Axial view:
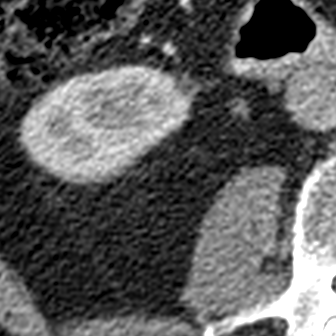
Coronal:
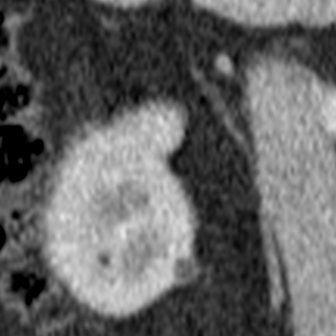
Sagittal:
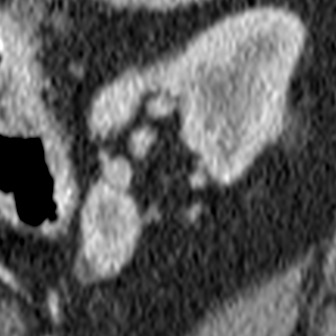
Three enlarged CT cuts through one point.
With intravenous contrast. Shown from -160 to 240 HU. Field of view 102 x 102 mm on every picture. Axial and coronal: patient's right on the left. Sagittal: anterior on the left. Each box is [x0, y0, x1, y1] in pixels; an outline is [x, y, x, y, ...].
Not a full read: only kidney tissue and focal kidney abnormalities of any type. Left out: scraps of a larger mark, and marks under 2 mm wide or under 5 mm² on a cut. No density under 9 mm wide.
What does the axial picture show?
Right kidney tissue: outline [128, 64, 139, 64, 149, 70, 160, 71, 170, 77, 175, 77, 179, 93, 191, 99, 191, 110, 185, 123, 175, 132, 168, 133, 156, 145, 147, 148, 141, 157, 125, 173, 119, 176, 110, 176, 107, 179, 90, 179, 80, 182, 40, 167, 33, 160, 33, 155, 24, 142, 23, 126, 30, 112, 42, 100, 46, 92, 51, 87, 59, 86, 74, 77, 79, 77, 83, 74, 93, 74, 103, 70, 118, 70], cut through its lower pole.
[{"finding": "focal lesion", "kidney": "right", "site": "medial part", "size": "7 x 6 mm", "location": "outline [180, 77, 191, 77, 194, 80, 197, 81, 198, 84, 197, 92, 191, 98, 186, 98, 179, 94, 179, 92, 176, 88, 176, 81]"}]
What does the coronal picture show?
Right kidney tissue: outline [148, 106, 173, 106, 178, 108, 181, 116, 182, 131, 178, 144, 167, 152, 163, 159, 162, 166, 169, 181, 188, 200, 191, 206, 194, 215, 194, 247, 191, 255, 177, 261, 175, 265, 175, 285, 162, 297, 156, 299, 149, 307, 134, 316, 124, 319, 109, 319, 96, 316, 85, 308, 49, 267, 43, 247, 42, 214, 52, 181, 58, 176, 61, 162, 73, 143, 96, 126, 107, 125, 132, 111, 138, 111].
[{"finding": "focal lesion", "kidney": "right", "site": "medial lower pole", "size": "9 x 8 mm", "location": "outline [189, 255, 193, 256, 198, 263, 197, 277, 191, 279, 186, 283, 179, 283, 176, 281, 176, 270, 174, 265, 178, 259, 187, 257]"}]
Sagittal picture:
Right kidney tissue: in two parts, outline [102, 189, 113, 191, 127, 199, 136, 213, 137, 220, 135, 247, 123, 268, 112, 277, 100, 276, 92, 261, 82, 252, 82, 216, 86, 201, 91, 194] and outline [257, 2, 280, 3, 294, 16, 300, 26, 301, 50, 288, 86, 283, 135, 278, 142, 269, 142, 263, 148, 251, 168, 234, 184, 225, 188, 218, 188, 207, 179, 188, 143, 185, 109, 160, 86, 151, 86, 142, 94, 133, 114, 121, 129, 102, 132, 93, 128, 93, 109, 100, 101, 109, 83, 122, 78, 129, 72, 143, 75, 150, 67, 168, 60, 183, 50, 199, 33, 224, 21, 234, 13, 246, 11, 252, 4].
[{"finding": "focal lesion", "kidney": "right", "site": "lower pole", "size": "8 x 7 mm", "location": "outline [85, 255, 93, 261, 98, 271, 99, 276, 92, 282, 83, 281, 75, 268, 75, 260]"},
{"finding": "focal lesion", "kidney": "right", "notes": "only its edge is cut here", "location": "outline [287, 121, 293, 121, 299, 127, 298, 132, 298, 145, 299, 148, 296, 150, 290, 149, 286, 144, 285, 133, 283, 127]"}]
The focal lesion at [174, 75, 200, 100] (axial), [172, 253, 200, 285] (coronal) and [73, 253, 101, 284] (sagittal) is one and the same: right kidney, medial lower pole, 7 mm wide, 7 mm deep and 9 mm tall on these cuts.